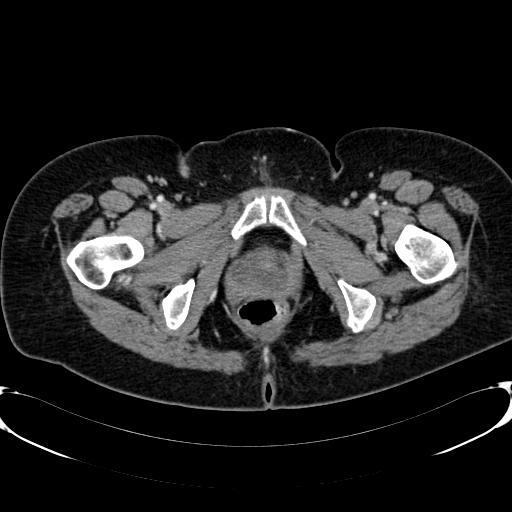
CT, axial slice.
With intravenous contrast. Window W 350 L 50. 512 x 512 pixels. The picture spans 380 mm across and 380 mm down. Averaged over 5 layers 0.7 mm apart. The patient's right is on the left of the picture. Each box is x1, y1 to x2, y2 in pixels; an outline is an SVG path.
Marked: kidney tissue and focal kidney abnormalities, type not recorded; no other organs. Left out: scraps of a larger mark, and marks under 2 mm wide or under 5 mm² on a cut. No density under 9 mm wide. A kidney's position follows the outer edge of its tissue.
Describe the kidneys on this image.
No kidney is on this slice, which lies about 18 cm below the level of the kidney.